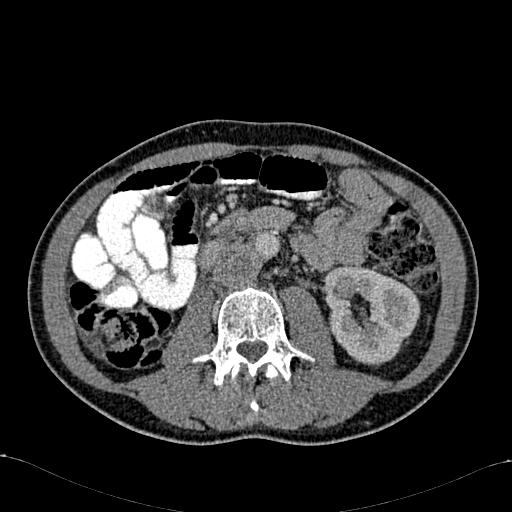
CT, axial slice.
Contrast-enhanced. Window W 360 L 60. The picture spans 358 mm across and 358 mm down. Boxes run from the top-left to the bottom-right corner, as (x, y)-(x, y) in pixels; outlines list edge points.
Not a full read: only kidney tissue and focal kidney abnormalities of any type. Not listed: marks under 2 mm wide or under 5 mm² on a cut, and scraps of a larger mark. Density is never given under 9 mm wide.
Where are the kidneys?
There is no right kidney. Left kidney tissue: outline (338, 267) (356, 267) (375, 270) (381, 275) (392, 277) (393, 279) (398, 280) (403, 285) (408, 286) (418, 297) (420, 305) (418, 323) (416, 324) (415, 329) (410, 334) (409, 338) (403, 341) (402, 348) (400, 349) (398, 355) (389, 362) (381, 363) (380, 365) (368, 365) (367, 363) (359, 362) (358, 360) (352, 358) (342, 348) (342, 346) (333, 335) (332, 327) (330, 326) (330, 313) (332, 312) (332, 311) (330, 310) (325, 299) (325, 277) (332, 270) (337, 269).
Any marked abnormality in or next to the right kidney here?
No.
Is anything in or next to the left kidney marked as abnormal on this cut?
No. The left kidney shows no marked abnormality here.